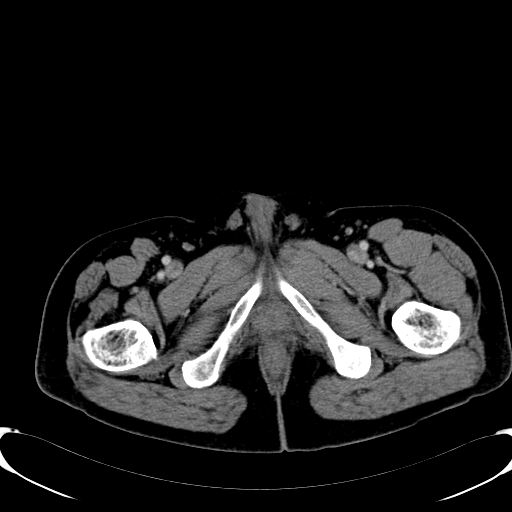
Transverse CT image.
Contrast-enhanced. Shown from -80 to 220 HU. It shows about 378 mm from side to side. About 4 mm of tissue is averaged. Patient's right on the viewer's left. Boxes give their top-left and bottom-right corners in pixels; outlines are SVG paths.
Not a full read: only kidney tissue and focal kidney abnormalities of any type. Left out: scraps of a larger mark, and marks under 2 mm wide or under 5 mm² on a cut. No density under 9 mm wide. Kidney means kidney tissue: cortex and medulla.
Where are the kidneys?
No kidney is on this slice, which lies about 19 cm below the level of the kidney.
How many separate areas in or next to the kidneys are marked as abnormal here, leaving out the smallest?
None.